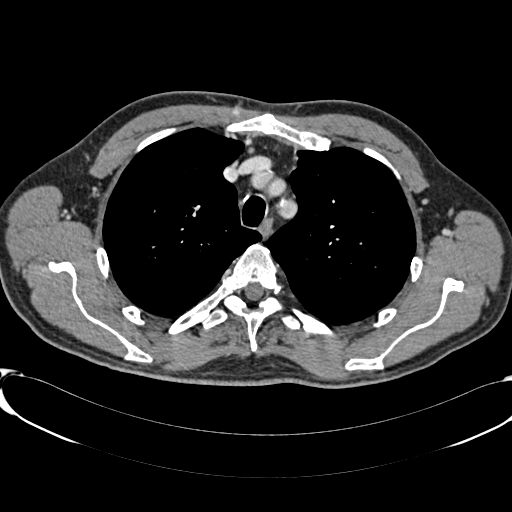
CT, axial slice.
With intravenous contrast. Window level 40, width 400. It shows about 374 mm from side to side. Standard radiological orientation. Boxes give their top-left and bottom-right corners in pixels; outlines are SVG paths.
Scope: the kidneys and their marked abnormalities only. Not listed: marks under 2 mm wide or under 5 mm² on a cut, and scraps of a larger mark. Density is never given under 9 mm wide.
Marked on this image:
The slice lies above the level of the kidneys, by roughly 20 cm; no kidney tissue is cut.